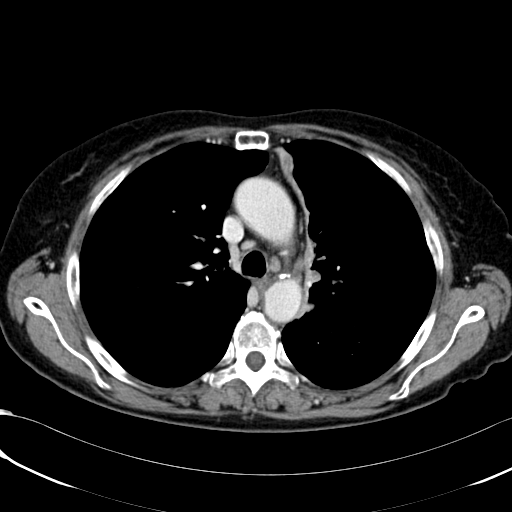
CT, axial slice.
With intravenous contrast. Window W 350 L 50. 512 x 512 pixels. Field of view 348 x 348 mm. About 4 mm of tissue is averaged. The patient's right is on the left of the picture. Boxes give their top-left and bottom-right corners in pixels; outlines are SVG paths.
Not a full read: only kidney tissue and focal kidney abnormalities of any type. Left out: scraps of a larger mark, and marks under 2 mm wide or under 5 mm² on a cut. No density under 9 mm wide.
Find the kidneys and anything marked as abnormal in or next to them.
No kidney is on this slice, which lies roughly 18 cm above the level of the kidneys.